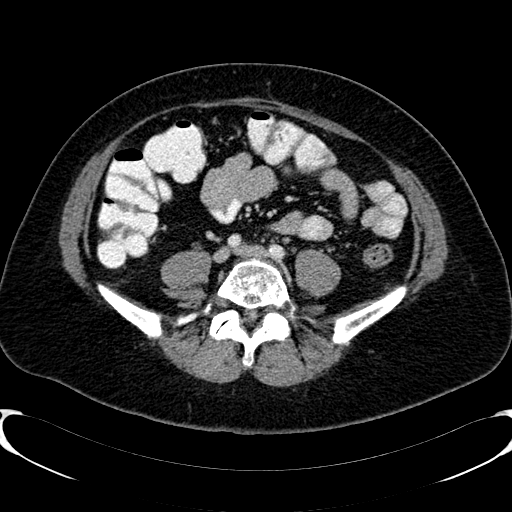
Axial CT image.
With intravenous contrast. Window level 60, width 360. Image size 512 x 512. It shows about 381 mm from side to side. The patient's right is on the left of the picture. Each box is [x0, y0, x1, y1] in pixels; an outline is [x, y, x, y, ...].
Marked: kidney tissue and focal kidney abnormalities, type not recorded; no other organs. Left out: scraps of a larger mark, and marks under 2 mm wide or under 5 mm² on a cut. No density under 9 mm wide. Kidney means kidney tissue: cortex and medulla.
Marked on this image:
No kidney is on this slice, which lies about 3 cm below the level of the kidneys.